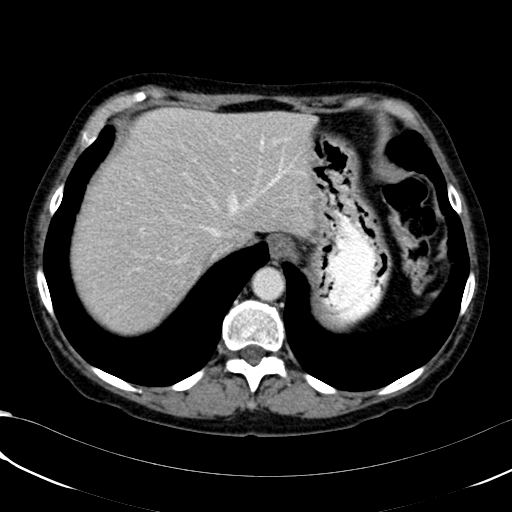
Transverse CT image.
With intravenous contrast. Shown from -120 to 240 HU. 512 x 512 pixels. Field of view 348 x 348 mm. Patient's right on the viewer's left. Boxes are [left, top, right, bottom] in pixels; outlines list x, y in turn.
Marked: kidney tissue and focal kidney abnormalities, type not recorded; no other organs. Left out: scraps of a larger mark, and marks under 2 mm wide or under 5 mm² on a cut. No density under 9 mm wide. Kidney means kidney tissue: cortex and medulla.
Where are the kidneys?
No kidney is on this slice, which lies roughly 3 cm above the level of the kidneys.
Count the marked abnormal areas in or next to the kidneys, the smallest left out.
None.